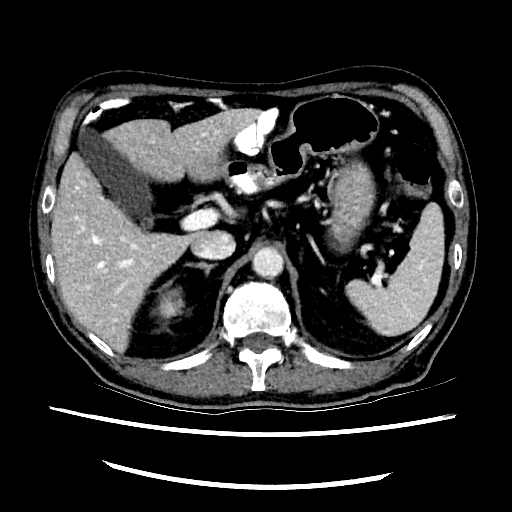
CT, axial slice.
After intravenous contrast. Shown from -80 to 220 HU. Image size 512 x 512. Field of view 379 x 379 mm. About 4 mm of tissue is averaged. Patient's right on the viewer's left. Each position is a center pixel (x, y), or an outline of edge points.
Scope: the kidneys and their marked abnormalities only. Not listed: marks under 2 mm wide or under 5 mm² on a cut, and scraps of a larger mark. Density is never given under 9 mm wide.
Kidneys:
Right kidney tissue: outline (171, 296) (181, 302) (181, 307) (173, 315) (165, 315) (160, 313) (159, 312) (159, 304) (163, 300) (168, 299), cut through its upper pole. The left kidney ends at about this level.
No focal abnormality is marked in the right kidney on this image.